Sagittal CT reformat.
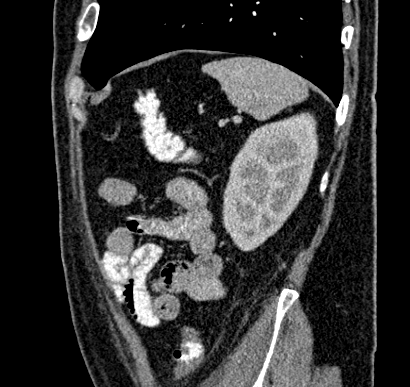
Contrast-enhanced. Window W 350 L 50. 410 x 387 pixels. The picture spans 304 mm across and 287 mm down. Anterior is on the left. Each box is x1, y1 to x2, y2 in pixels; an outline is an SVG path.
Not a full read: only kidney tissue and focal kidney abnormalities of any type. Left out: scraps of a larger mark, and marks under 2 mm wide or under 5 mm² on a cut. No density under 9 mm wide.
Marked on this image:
Left kidney tissue: outline M301 114H308L312 116L316 123L317 157L308 187L295 210L280 229L256 249L252 251H243L240 248H238L233 238L227 232L225 222L223 220V204L225 202L226 187L230 179L231 167L235 158L254 131H256L262 126L282 122L284 120L291 119Z.
The left kidney shows no marked lesion here.